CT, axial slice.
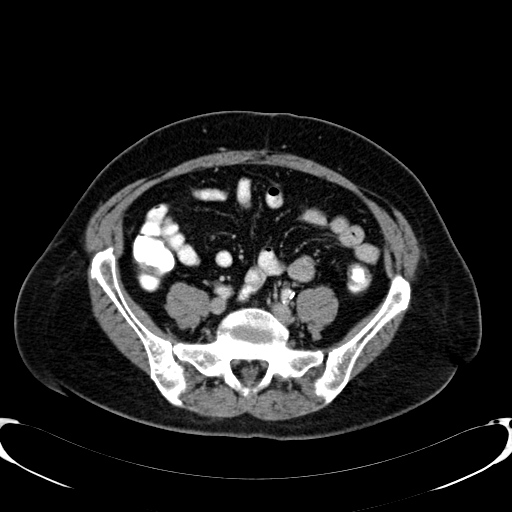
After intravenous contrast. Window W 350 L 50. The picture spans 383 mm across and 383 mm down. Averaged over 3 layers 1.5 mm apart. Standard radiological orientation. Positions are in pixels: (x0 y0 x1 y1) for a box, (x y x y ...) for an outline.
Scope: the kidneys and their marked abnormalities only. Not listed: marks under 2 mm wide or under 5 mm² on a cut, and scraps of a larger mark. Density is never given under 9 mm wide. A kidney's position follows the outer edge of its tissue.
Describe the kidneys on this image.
The slice lies below the level of the kidneys, by about 5 cm; no kidney tissue is cut.